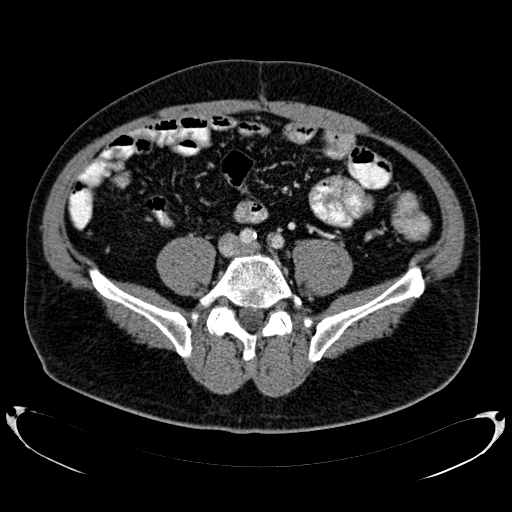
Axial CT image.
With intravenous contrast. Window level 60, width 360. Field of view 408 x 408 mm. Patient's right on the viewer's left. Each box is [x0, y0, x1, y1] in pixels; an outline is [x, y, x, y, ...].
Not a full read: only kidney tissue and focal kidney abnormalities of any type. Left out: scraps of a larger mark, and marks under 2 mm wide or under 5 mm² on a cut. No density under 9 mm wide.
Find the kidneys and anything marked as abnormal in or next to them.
No kidney is on this slice, which lies less than 3 cm below the level of the kidneys.